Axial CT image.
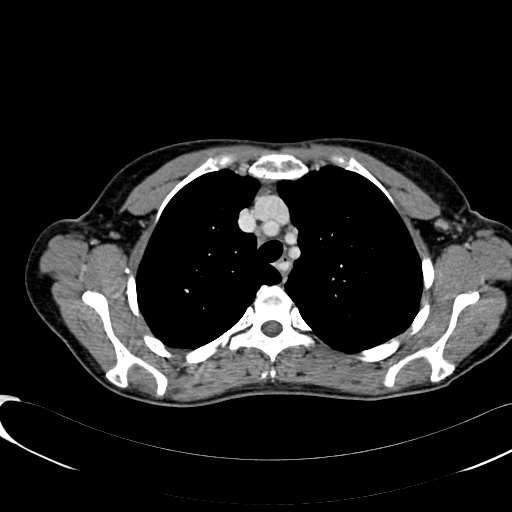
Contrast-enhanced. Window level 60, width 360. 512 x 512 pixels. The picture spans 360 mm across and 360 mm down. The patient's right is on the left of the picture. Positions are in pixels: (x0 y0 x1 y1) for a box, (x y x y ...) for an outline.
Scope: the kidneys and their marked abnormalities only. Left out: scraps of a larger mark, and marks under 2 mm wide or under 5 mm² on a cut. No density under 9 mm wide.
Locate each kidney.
The slice lies above the level of the kidneys, by about 19 cm; no kidney tissue is cut.
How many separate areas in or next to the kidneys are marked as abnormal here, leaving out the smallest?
None.